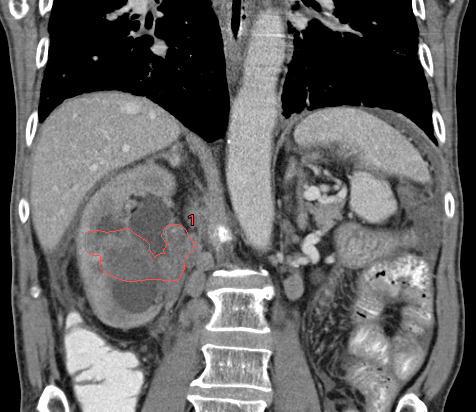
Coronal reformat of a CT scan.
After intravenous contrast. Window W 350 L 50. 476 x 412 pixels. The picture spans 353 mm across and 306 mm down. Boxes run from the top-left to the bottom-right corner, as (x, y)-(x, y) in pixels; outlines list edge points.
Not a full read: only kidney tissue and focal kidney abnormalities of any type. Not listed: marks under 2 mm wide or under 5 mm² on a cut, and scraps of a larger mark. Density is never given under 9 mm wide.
Right kidney tissue: outline (147, 163) (153, 163) (157, 165) (171, 175) (175, 193) (171, 196) (158, 196) (148, 192) (140, 192) (133, 194) (121, 213) (122, 227) (118, 231) (93, 232) (87, 235) (87, 249) (91, 253) (100, 254) (102, 256) (102, 268) (110, 274) (116, 276) (113, 282) (109, 285) (108, 297) (117, 304) (120, 310) (124, 310) (129, 313) (139, 313) (158, 303) (161, 305) (159, 313) (150, 323) (146, 325) (134, 326) (131, 328) (113, 328) (111, 326) (108, 326) (97, 316) (93, 305) (88, 299) (88, 295) (85, 292) (83, 285) (83, 276) (79, 270) (80, 264) (78, 261) (76, 251) (75, 231) (80, 213) (90, 197) (96, 191) (111, 178). No left kidney tissue is outlined on this cut, only the lesion.
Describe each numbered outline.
1. 79 x 43 mm lesion of the right kidney, medial part, mean about 35 HU.
Marked but not outlined on the picture:
Left renal lesion, at (310, 269)-(326, 284); only its edge is cut here.